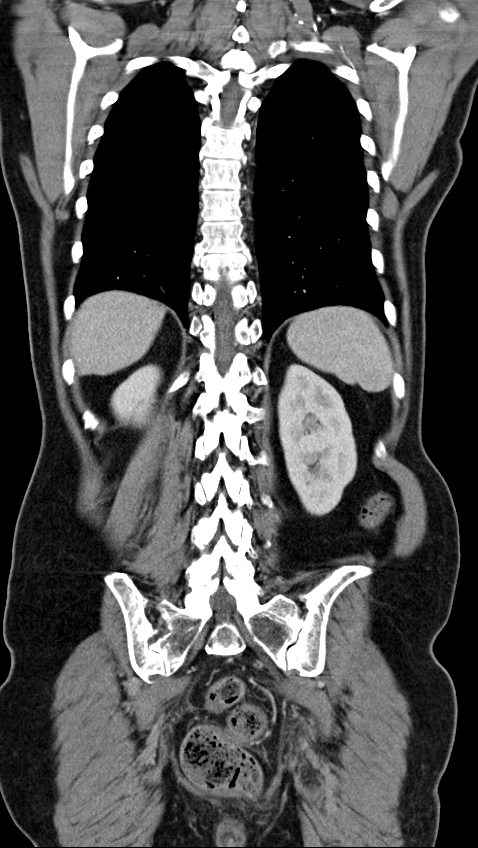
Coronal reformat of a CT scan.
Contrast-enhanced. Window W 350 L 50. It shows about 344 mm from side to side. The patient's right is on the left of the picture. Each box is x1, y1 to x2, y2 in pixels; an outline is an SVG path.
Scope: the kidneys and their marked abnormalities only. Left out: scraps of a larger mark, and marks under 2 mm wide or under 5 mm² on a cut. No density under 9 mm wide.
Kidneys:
The right renal parenchyma is at x1=109 y1=363 x2=163 y2=429. The left renal parenchyma is at x1=276 y1=362 x2=359 y2=518.
No abnormality is recorded in either kidney on this cut.